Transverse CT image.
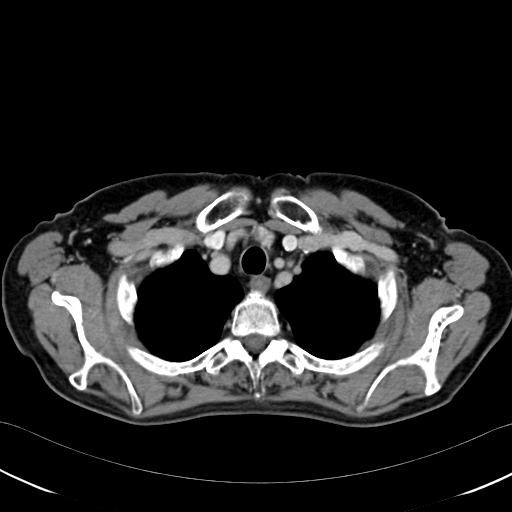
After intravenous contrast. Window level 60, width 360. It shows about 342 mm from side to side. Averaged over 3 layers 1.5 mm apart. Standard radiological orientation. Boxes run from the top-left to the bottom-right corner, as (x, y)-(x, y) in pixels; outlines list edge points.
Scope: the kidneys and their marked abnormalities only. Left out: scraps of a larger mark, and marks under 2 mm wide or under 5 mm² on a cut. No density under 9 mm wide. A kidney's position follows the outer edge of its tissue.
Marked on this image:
No kidney is on this slice, which lies roughly 24 cm above the level of the kidneys.